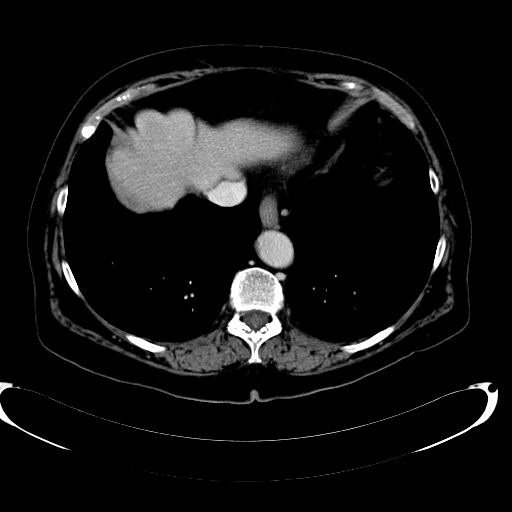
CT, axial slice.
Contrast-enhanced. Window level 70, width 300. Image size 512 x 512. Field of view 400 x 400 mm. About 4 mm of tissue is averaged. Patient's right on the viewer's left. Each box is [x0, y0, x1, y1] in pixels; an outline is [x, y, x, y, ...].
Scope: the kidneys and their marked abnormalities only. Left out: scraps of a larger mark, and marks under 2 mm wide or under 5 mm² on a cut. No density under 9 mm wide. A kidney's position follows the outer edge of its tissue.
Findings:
This slice is roughly 6 cm above the level of the kidneys and shows no kidney.